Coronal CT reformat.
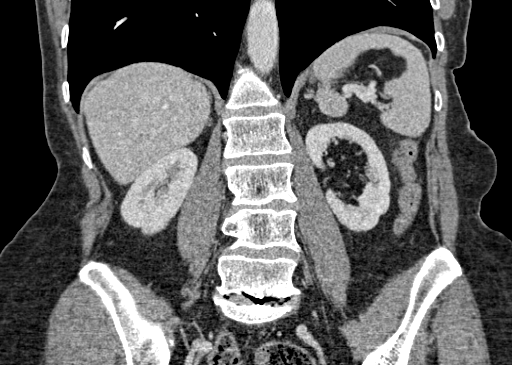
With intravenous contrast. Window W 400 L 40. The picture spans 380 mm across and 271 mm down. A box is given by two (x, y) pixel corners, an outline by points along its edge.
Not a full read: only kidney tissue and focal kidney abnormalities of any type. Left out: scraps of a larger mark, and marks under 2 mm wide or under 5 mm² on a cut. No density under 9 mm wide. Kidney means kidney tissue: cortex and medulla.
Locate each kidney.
Right kidney tissue: outline (181, 148) (189, 148) (194, 153) (197, 158) (197, 166) (195, 168) (193, 180) (190, 184) (190, 187) (186, 193) (185, 198) (175, 214) (168, 220) (168, 222) (162, 228) (156, 231) (146, 231) (142, 228) (130, 225) (124, 219) (123, 214) (121, 212) (121, 206) (132, 184) (154, 162) (158, 161) (168, 153) (171, 153). Left kidney tissue: outline (329, 123) (353, 124) (359, 129) (363, 130) (371, 136) (376, 143) (387, 165) (390, 180) (388, 208) (387, 211) (380, 217) (376, 225) (369, 230) (353, 230) (343, 224) (340, 219) (334, 214) (326, 193) (331, 190) (343, 202) (350, 203) (353, 205) (355, 205) (358, 202) (358, 197) (365, 188) (365, 184) (367, 181) (366, 168) (369, 164) (368, 156) (362, 147) (358, 143) (349, 139) (342, 139) (339, 137) (337, 139) (332, 140) (322, 157) (323, 163) (325, 166) (324, 170) (319, 170) (314, 165) (307, 150) (306, 137) (309, 130) (317, 124).
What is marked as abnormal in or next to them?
No abnormality is recorded in either kidney on this cut.